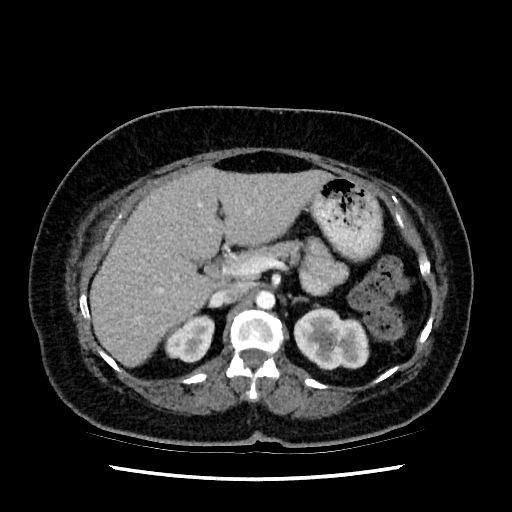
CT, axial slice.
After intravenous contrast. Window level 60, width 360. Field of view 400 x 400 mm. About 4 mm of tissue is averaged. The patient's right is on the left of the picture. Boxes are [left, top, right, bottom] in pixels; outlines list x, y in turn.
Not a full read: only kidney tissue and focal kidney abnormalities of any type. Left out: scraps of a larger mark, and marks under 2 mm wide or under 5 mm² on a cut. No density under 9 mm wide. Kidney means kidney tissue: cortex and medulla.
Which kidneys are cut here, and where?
The right renal parenchyma is at [164, 315, 216, 364]; the slice crosses its upper pole. Left kidney tissue: [292, 306, 371, 372], cut through its upper pole.
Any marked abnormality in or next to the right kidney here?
No. The right kidney shows no marked lesion here.
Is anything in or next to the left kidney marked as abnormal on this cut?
No. No lesion is recorded in the left kidney on this cut.